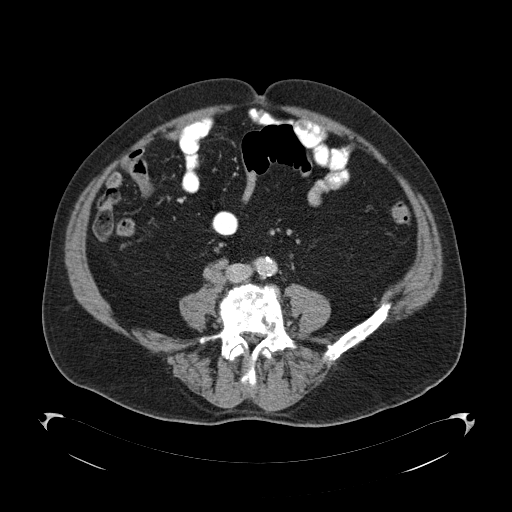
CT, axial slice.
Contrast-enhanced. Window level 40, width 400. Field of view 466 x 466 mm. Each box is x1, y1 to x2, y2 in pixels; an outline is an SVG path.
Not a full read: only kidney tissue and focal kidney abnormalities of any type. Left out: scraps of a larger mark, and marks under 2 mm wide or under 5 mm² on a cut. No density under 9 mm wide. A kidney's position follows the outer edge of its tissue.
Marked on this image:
This slice is about 5 cm below the level of the kidneys and shows no kidney.